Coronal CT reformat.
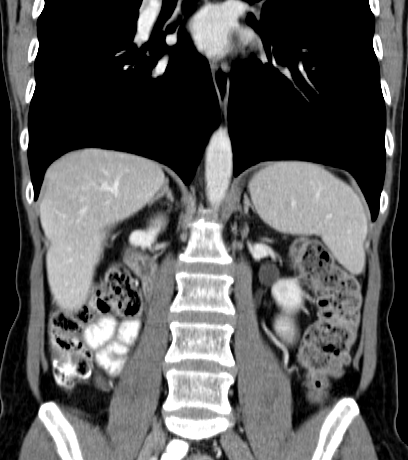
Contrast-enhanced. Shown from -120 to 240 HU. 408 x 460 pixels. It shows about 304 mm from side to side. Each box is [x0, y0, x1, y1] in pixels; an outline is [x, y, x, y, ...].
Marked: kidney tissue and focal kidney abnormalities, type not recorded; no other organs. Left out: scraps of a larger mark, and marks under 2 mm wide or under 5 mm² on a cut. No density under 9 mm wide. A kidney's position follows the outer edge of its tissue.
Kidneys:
The right renal parenchyma is at [151, 216, 164, 232]. Left kidney tissue: outline [283, 278, 292, 278, 298, 281, 301, 286, 303, 293, 303, 302, 301, 307, 296, 312, 287, 312, 282, 308, 280, 308, 274, 299, 273, 287, 279, 279].
No focal abnormality is marked in either kidney on this image.